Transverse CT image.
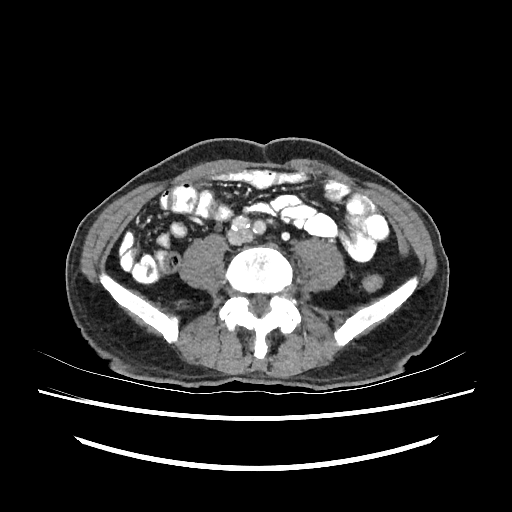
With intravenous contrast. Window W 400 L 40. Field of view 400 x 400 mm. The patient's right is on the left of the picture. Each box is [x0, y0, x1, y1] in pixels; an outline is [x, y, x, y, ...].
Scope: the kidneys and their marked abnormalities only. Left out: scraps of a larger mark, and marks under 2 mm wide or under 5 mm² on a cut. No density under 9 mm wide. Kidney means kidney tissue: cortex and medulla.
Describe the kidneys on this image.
The slice lies below the level of the kidneys, by roughly 3 cm; no kidney tissue is cut.